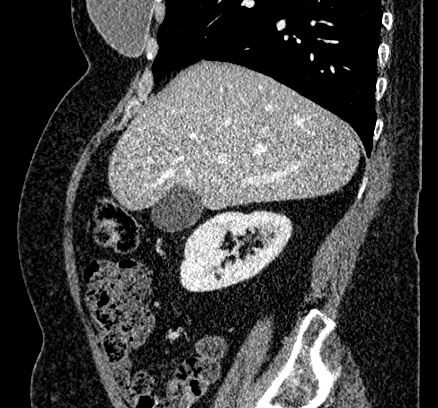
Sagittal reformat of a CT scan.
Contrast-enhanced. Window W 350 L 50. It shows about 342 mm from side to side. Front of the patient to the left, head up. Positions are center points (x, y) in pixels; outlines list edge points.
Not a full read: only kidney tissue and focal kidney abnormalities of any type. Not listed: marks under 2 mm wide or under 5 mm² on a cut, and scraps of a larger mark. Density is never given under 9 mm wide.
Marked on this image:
Right kidney tissue: outline (230, 211) (237, 212) (239, 214) (253, 214) (258, 211) (270, 211) (276, 212) (280, 215) (287, 217) (292, 226) (292, 232) (288, 239) (288, 242) (279, 255) (261, 271) (254, 276) (241, 282) (224, 288) (206, 291) (190, 290) (184, 287) (181, 277) (181, 269) (185, 258) (185, 249) (187, 242) (195, 232) (208, 221) (219, 214) (223, 214) (225, 212).
No focal lesion is recorded in the right kidney on this cut.